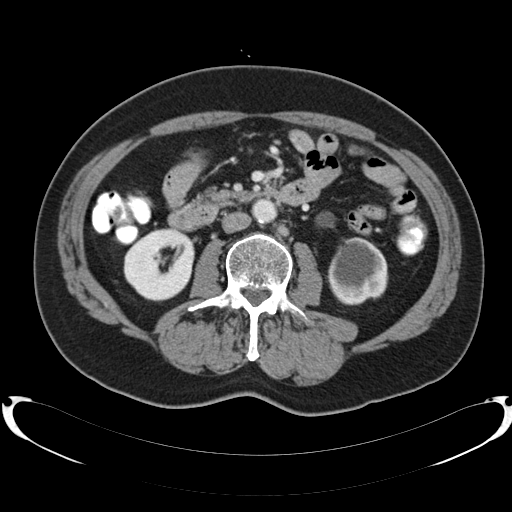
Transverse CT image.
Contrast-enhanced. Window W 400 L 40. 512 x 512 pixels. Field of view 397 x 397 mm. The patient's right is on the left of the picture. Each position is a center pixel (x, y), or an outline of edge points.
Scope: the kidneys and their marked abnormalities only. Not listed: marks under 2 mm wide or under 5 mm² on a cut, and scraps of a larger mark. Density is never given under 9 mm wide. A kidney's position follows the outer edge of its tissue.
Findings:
Right kidney tissue: outline (156, 230) (177, 231) (185, 234) (190, 237) (194, 250) (191, 275) (187, 284) (179, 293) (174, 295) (173, 297) (164, 300) (152, 300) (144, 297) (139, 293) (137, 289) (135, 289) (130, 284) (124, 274) (124, 263) (126, 254) (143, 237). Left kidney tissue: outline (355, 238) (364, 239) (371, 242) (380, 251) (387, 262) (388, 280) (386, 290) (380, 297) (369, 298) (359, 304) (347, 304) (343, 303) (341, 300) (335, 297) (333, 291) (330, 288) (329, 270) (334, 258) (337, 257) (337, 271) (339, 277) (343, 283) (350, 285) (359, 284) (360, 282) (368, 278) (377, 264) (376, 256) (370, 248) (346, 244) (348, 240); the slice crosses its lower third.
No focal abnormality is marked in either kidney on this image.